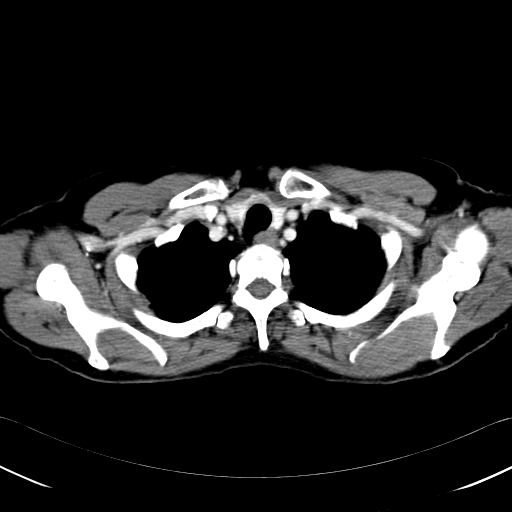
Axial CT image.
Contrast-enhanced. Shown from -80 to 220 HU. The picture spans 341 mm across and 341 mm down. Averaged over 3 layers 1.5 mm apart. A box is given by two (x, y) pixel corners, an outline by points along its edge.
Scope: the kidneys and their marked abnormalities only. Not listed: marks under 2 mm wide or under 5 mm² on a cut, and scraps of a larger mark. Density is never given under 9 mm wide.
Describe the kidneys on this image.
This slice is about 21 cm above the level of the kidneys and shows no kidney.